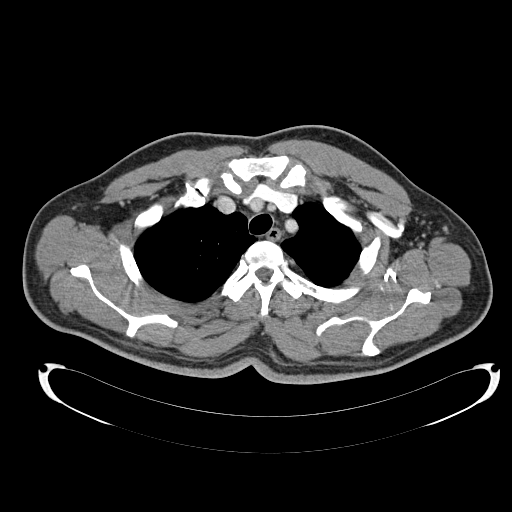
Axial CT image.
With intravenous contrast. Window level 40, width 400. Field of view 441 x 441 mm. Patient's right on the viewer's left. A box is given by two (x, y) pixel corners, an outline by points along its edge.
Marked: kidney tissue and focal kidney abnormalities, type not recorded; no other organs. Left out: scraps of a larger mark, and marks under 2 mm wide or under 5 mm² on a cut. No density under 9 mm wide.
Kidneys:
No kidney is on this slice, which lies about 21 cm above the level of the kidneys.